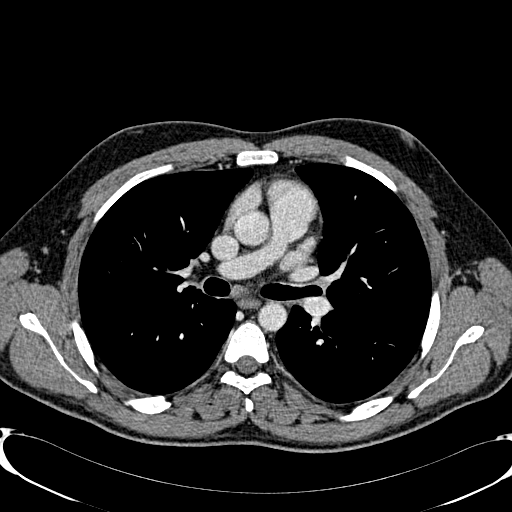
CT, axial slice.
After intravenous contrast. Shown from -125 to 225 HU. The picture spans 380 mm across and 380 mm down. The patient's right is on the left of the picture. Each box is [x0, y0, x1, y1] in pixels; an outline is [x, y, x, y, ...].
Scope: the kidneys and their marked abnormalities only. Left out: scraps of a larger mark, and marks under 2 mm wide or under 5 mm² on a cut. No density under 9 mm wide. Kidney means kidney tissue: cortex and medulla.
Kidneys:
No kidney is on this slice, which lies roughly 14 cm above the level of the kidneys.